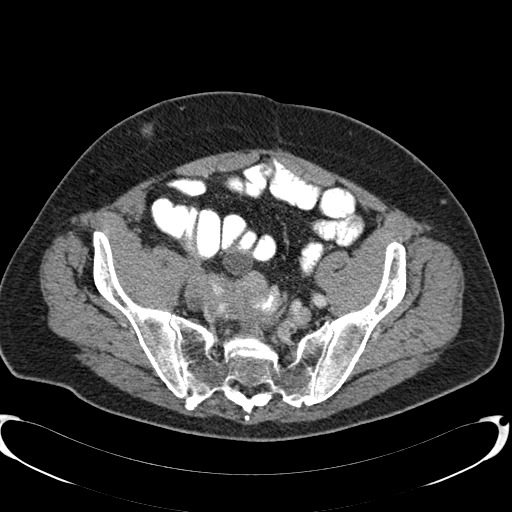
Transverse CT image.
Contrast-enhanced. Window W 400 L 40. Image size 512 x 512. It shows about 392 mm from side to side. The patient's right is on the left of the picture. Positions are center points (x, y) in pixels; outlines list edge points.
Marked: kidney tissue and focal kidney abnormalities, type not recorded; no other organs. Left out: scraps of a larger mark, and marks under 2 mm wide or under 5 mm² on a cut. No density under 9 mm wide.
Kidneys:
No kidney is on this slice, which lies about 8 cm below the level of the kidneys.